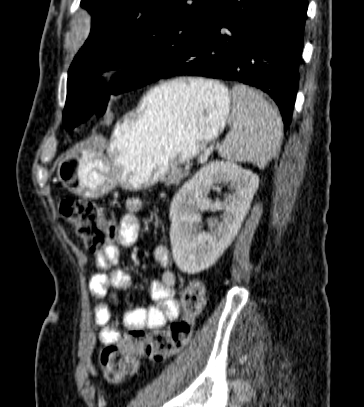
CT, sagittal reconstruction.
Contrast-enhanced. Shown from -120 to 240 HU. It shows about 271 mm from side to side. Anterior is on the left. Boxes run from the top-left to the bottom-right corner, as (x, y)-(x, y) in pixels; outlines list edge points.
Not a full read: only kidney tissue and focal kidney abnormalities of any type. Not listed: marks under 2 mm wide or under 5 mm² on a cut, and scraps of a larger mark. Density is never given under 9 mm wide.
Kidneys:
Left kidney tissue: (167, 159)-(261, 276).